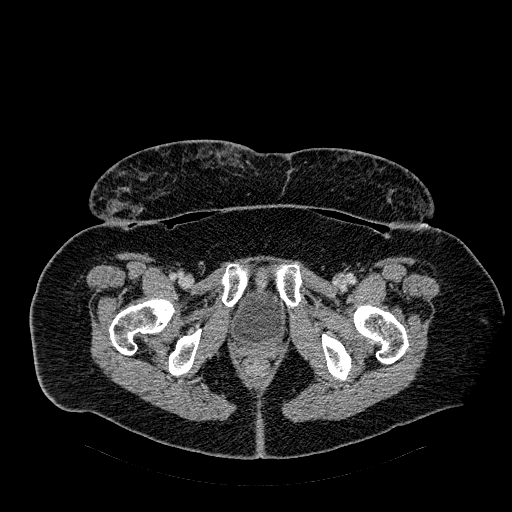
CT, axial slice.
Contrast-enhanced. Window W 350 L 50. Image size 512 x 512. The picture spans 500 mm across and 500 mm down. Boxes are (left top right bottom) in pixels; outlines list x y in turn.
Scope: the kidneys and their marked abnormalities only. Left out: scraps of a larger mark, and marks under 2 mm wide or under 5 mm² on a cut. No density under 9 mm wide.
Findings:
The slice lies below the level of the kidneys, by about 24 cm; no kidney tissue is cut.